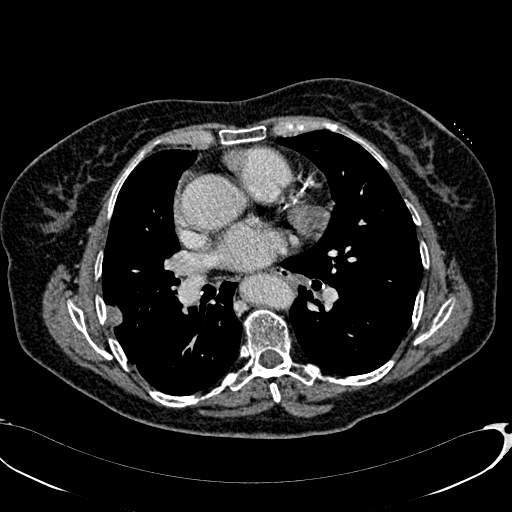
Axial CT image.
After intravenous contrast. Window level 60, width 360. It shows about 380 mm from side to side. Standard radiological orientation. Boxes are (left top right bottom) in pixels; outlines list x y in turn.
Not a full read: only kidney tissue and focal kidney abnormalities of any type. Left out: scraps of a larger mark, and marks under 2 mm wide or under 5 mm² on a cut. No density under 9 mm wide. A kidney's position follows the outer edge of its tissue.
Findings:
No kidney is on this slice, which lies roughly 13 cm above the level of the kidneys.